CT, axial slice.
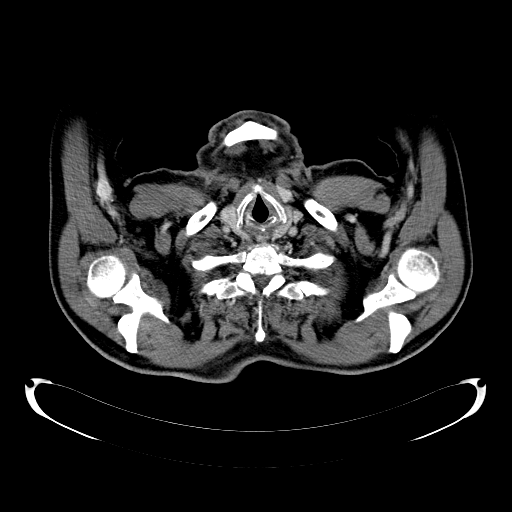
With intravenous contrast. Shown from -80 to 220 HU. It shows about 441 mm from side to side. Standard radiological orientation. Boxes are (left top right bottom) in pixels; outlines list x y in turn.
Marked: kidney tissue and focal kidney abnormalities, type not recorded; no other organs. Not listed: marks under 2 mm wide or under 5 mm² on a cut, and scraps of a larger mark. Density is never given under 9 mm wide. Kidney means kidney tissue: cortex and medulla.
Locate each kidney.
This slice is about 27 cm above the level of the kidneys and shows no kidney.
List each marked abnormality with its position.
None.